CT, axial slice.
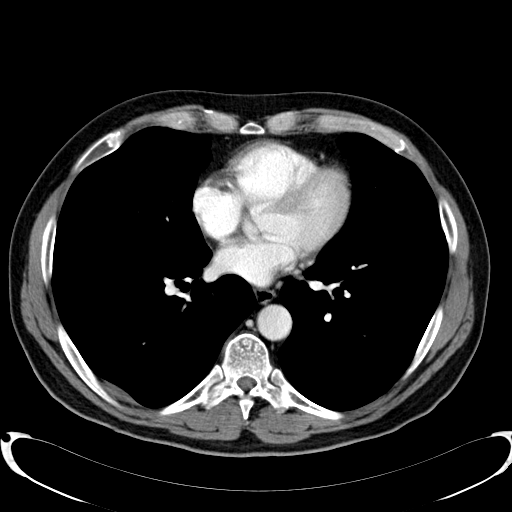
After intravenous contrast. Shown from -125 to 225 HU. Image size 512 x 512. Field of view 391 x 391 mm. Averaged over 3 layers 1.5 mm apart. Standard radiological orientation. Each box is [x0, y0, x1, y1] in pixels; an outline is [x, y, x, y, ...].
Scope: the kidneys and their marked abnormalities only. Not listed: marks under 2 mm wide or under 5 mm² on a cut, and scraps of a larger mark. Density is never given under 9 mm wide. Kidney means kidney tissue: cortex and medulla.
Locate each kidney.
No kidney is on this slice, which lies about 13 cm above the level of the kidney.
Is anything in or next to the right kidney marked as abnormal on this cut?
No.
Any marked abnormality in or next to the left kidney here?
No.